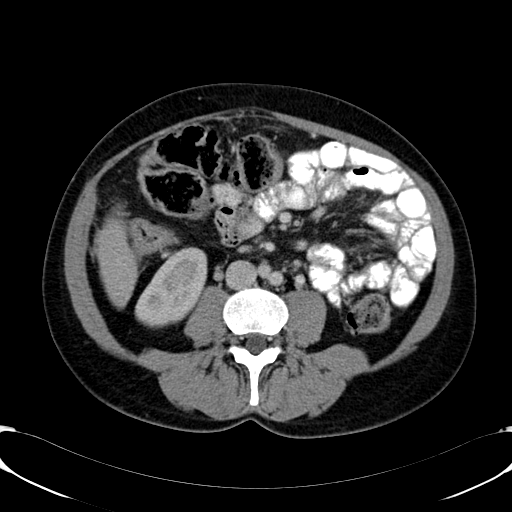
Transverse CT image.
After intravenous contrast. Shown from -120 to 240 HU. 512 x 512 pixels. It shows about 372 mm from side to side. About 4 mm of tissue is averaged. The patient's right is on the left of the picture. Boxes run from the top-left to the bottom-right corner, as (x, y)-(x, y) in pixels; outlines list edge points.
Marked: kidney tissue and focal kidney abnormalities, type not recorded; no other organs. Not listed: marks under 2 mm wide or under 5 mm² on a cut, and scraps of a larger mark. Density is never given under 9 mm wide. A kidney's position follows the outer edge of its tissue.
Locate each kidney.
Right kidney tissue: (133, 246)-(210, 330), at the level of its lower third. No left kidney on this image.
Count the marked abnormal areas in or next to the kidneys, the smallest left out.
None.
The right kidney shows no marked focal abnormality here.